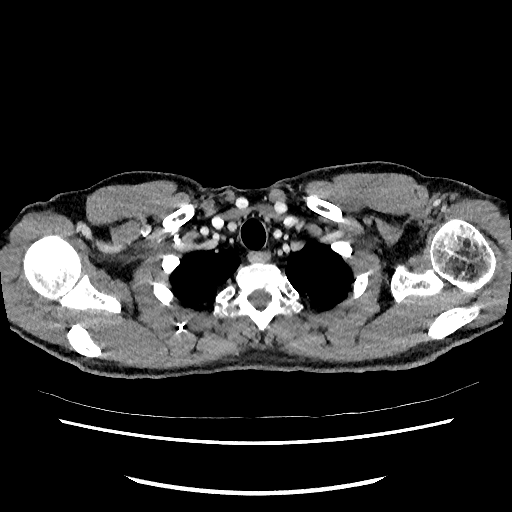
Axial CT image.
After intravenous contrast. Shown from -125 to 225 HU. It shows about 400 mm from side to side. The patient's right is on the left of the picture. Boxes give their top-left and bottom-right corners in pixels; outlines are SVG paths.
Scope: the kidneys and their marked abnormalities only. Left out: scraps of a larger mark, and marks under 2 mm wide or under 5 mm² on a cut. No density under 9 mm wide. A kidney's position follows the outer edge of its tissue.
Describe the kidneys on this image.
The slice lies above the level of the kidneys, by roughly 27 cm; no kidney tissue is cut.